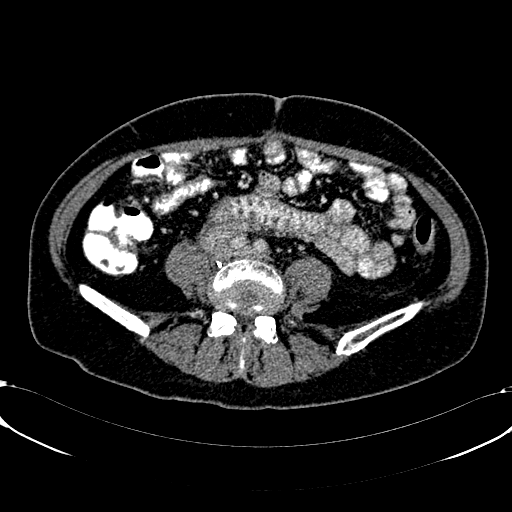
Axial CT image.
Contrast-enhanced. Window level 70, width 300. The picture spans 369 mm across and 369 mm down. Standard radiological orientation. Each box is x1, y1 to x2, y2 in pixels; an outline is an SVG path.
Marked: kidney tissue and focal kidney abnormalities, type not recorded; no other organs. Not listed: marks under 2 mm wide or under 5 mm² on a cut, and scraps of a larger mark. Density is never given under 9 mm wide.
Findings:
No kidney is on this slice, which lies about 3 cm below the level of the kidneys.